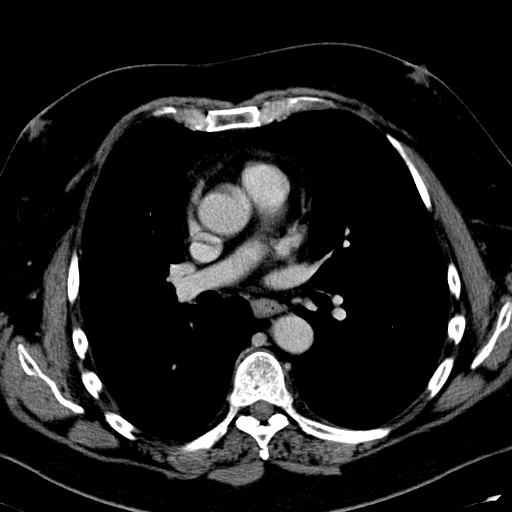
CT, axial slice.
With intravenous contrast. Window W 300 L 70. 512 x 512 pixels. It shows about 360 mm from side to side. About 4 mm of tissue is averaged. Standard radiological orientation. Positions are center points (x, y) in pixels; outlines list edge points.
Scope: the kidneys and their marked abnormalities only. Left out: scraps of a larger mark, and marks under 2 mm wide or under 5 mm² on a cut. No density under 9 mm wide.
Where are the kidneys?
No kidney is on this slice, which lies about 14 cm above the level of the kidneys.
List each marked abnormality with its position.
None.